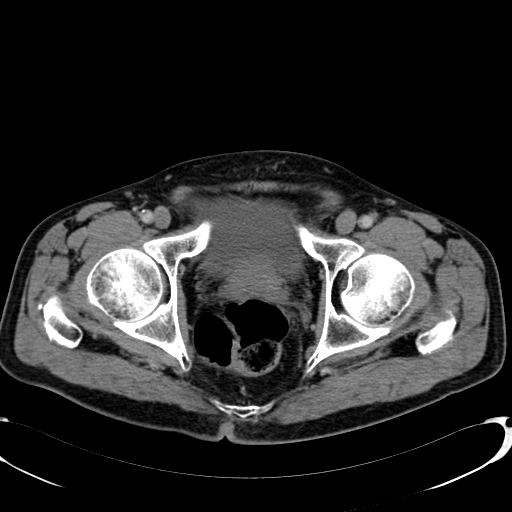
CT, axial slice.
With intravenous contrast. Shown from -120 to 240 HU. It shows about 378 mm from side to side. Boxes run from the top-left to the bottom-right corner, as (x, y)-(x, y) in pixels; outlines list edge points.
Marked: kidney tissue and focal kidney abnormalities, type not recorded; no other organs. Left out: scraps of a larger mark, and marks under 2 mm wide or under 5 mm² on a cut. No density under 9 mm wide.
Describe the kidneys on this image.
No kidney is on this slice, which lies roughly 14 cm below the level of the kidneys.